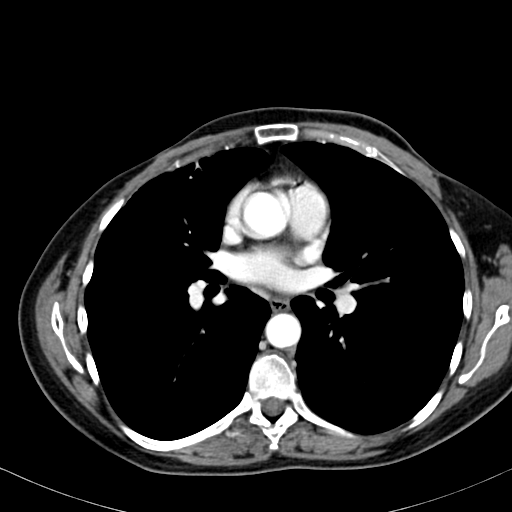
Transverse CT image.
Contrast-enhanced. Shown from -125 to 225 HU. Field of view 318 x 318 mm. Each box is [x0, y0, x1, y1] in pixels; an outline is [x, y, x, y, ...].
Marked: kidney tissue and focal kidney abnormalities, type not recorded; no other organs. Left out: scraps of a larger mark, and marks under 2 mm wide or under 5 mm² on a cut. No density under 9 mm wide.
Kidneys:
No kidney is on this slice, which lies about 13 cm above the level of the kidneys.